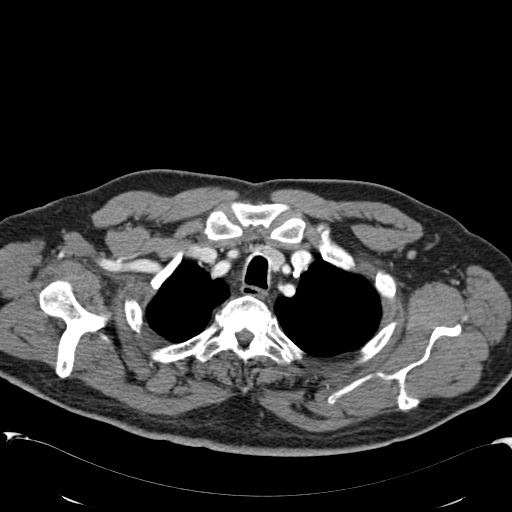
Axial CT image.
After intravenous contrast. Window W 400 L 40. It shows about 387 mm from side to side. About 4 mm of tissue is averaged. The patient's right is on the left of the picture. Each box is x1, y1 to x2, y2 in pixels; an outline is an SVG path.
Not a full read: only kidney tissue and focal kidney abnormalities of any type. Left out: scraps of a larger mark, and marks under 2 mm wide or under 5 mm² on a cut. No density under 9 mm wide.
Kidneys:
The slice lies above the level of the kidneys, by roughly 23 cm; no kidney tissue is cut.